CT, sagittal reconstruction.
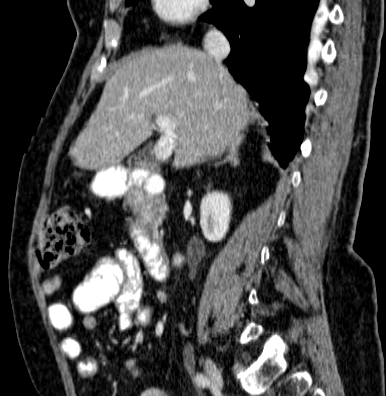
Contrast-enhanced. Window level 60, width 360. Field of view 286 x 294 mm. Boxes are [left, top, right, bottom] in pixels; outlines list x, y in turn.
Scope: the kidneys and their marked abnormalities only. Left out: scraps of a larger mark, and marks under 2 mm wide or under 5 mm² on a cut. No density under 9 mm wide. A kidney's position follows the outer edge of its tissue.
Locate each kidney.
Right kidney [199, 190, 232, 245].
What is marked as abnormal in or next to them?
No focal abnormality is marked in the right kidney on this image.